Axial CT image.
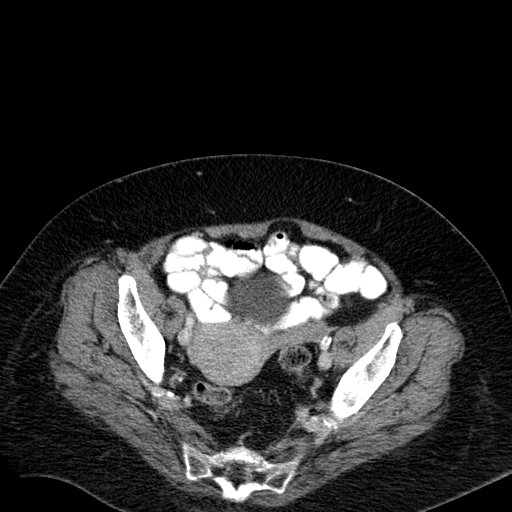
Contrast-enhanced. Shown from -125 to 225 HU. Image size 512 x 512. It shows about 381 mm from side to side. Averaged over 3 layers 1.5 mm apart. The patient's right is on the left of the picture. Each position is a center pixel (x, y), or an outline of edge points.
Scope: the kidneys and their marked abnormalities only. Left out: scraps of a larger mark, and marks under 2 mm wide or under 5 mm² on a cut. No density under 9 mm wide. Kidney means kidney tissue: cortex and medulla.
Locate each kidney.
This slice is roughly 11 cm below the level of the kidneys and shows no kidney.
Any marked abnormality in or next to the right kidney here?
No.
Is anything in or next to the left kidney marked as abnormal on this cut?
No.